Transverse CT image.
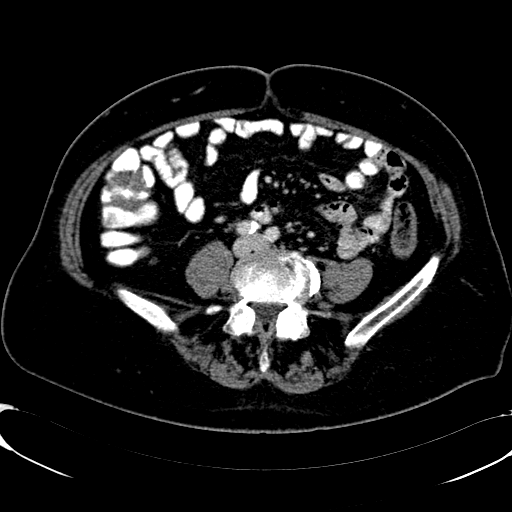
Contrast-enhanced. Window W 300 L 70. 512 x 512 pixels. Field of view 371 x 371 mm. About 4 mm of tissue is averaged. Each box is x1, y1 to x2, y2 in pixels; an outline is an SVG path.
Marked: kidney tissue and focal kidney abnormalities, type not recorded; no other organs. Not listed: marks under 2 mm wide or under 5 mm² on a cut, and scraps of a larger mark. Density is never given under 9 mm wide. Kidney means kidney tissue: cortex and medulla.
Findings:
The slice lies below the level of the kidneys, by less than 3 cm; no kidney tissue is cut.